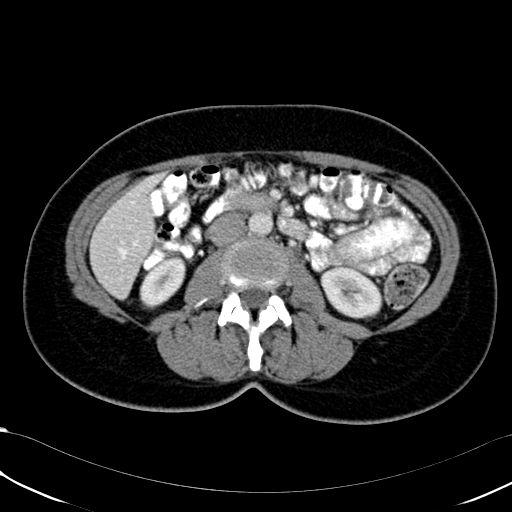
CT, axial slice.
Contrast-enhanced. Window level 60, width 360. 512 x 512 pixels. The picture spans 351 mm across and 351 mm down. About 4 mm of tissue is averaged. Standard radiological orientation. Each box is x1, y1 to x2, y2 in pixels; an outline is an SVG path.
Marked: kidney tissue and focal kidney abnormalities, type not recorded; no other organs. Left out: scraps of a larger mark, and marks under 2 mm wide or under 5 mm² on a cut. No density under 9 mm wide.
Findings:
Right kidney tissue: outline M171 258H177L178 260L182 261L185 265L184 279L182 280L181 286L178 288L177 292L173 293L168 299L164 300L159 305H146L141 300V284L143 283L144 277L149 272V270L152 269L153 265L161 264L163 261L170 260Z; the slice crosses its lower pole. Left kidney tissue: outline M335 267L353 268L354 270L359 271L364 276L368 277L375 284L376 288L379 290V294L381 295V308L376 314L372 315L371 317L353 318L343 314L342 312L334 308L333 304L328 299L324 288L322 287L321 277L325 271Z, at the level of its lower pole.
No focal abnormality is marked in either kidney on this image.